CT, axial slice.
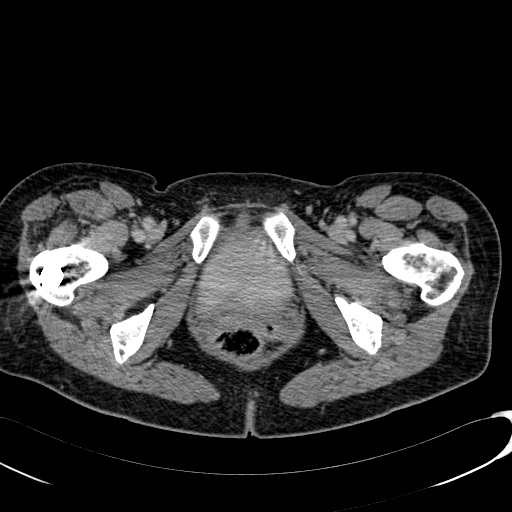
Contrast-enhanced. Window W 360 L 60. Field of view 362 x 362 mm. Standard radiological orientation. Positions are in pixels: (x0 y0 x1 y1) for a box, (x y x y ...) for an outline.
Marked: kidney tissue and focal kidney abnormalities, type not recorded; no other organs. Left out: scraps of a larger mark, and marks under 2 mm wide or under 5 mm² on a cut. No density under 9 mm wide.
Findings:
This slice is roughly 22 cm below the level of the kidneys and shows no kidney.